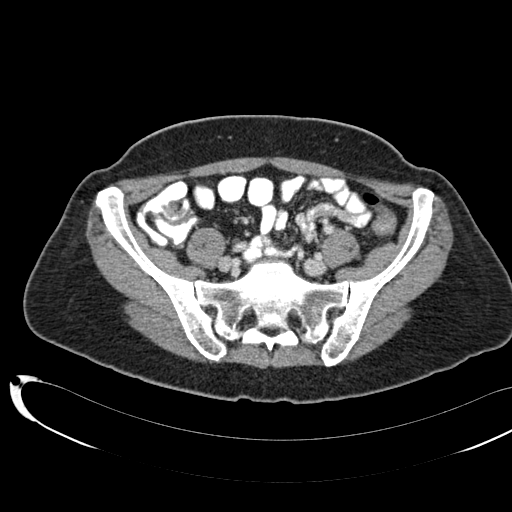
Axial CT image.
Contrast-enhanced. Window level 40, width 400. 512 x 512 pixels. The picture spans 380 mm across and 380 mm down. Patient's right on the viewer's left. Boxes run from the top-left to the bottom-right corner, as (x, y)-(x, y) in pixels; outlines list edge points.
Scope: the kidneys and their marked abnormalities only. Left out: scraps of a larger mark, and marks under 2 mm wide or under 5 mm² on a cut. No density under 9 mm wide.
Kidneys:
The slice lies below the level of the kidneys, by about 7 cm; no kidney tissue is cut.